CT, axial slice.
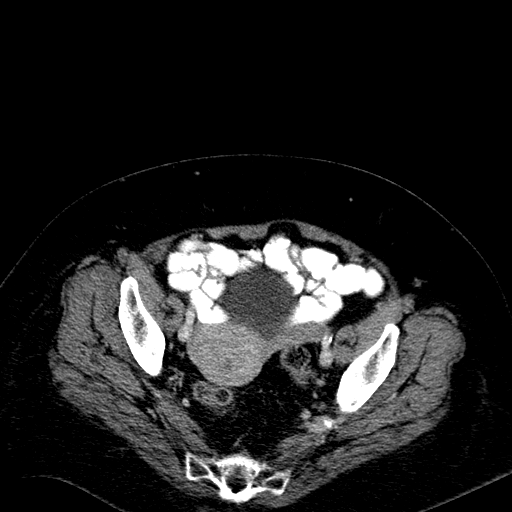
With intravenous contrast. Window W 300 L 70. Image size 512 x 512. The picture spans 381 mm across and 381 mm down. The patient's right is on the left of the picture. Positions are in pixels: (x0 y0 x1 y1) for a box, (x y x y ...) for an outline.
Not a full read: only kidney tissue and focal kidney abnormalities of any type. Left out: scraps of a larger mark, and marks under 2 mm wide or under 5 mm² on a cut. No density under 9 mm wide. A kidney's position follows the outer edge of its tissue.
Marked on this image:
The slice lies below the level of the kidneys, by about 11 cm; no kidney tissue is cut.